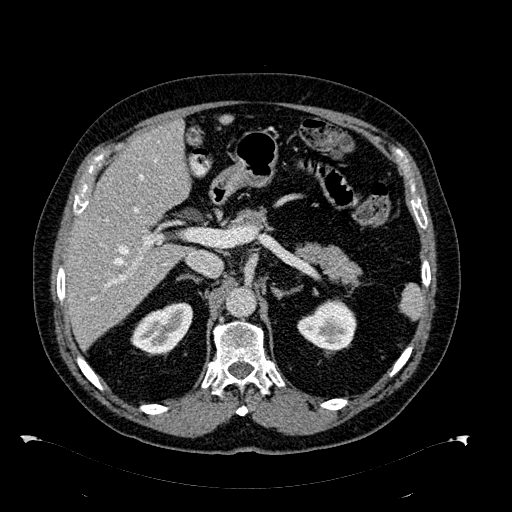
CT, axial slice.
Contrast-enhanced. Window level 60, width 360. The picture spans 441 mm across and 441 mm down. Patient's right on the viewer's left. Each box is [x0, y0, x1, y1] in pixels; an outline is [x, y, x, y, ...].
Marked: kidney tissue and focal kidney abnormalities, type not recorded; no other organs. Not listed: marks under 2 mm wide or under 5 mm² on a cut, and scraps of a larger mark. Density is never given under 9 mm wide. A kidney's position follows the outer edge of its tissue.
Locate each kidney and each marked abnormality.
Right kidney tissue: outline [176, 303, 186, 303, 190, 305, 193, 311, 192, 324, 190, 325, 185, 336, 178, 343, 178, 345, 174, 347, 171, 351, 161, 354, 150, 354, 144, 351, 143, 349, 136, 347, 132, 342, 132, 336, 134, 335, 134, 332, 140, 320, 149, 315, 151, 312, 162, 310, 168, 305]; the slice crosses its upper pole. Left kidney tissue: outline [333, 300, 339, 300, 345, 303, 354, 313, 356, 320, 356, 327, 351, 344, 345, 348, 339, 349, 338, 351, 329, 351, 328, 349, 318, 347, 305, 338, 297, 327, 301, 318, 309, 315, 320, 304, 326, 301], at the level of its upper pole.
No focal abnormality is marked in either kidney on this image.